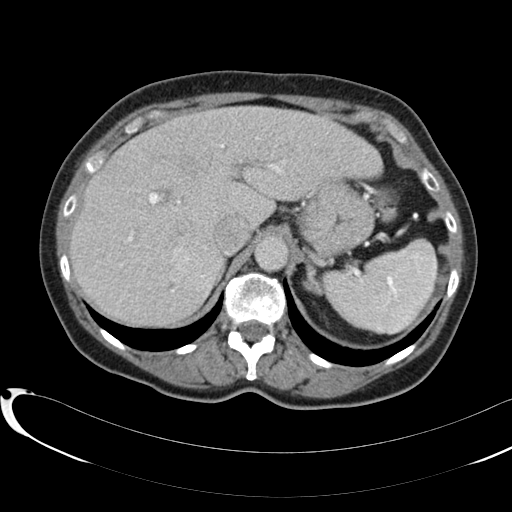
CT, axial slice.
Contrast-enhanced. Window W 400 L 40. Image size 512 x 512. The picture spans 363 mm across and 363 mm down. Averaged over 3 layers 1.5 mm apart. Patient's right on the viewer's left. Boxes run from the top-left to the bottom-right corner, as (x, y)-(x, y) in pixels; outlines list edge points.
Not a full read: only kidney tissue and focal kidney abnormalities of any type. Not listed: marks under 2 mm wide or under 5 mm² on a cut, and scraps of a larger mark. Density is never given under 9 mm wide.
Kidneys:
This slice is less than 3 cm above the level of the kidneys and shows no kidney.